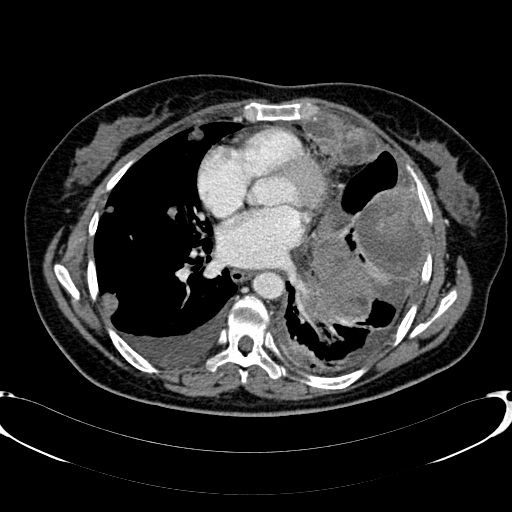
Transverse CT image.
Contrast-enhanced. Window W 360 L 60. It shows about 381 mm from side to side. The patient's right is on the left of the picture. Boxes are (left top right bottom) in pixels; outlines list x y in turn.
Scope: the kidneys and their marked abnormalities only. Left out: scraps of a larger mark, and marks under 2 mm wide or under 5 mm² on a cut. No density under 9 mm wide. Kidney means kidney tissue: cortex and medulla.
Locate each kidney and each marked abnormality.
No kidney is on this slice, which lies about 9 cm above the level of the kidneys.